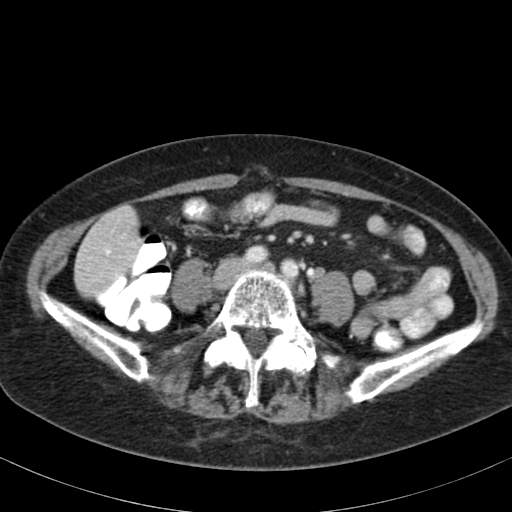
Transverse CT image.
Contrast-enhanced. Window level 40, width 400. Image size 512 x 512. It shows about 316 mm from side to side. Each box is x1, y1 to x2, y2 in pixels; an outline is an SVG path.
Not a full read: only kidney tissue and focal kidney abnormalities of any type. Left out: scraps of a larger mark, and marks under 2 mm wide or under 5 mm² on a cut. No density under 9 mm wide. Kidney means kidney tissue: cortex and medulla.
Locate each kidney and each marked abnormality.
This slice is about 5 cm below the level of the kidneys and shows no kidney.